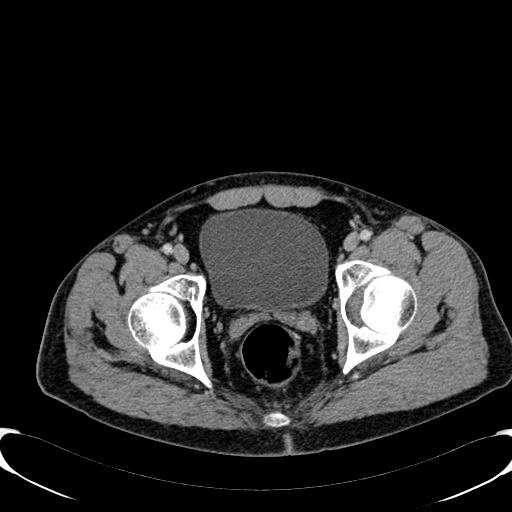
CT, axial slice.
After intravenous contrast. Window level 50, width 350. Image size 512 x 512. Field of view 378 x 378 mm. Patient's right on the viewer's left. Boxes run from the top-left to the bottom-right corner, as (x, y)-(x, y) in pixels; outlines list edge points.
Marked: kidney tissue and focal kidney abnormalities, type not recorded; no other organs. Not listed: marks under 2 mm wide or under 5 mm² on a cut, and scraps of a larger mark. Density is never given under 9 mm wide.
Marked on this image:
No kidney is on this slice, which lies roughly 14 cm below the level of the kidney.